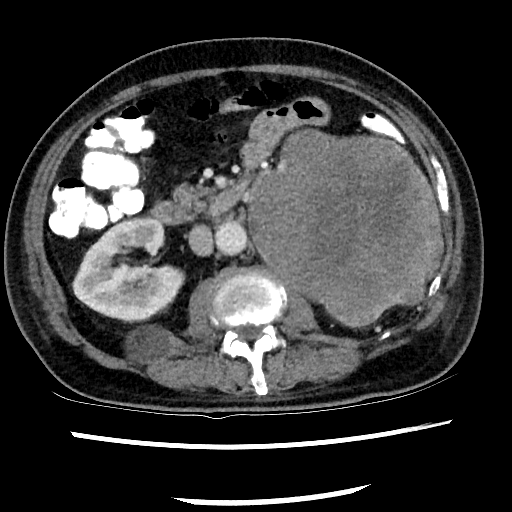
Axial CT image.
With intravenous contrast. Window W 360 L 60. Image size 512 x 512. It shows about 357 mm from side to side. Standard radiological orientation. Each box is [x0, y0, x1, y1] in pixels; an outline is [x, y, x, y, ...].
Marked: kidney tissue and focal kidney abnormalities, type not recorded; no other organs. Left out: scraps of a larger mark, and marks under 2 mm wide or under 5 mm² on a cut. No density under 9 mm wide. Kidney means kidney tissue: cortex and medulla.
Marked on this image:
Right kidney tissue: [71, 217, 187, 325]; the slice crosses its interpolar region. On the left, this cut meets only the abnormality; it joins the kidney tissue on other slices.
The left kidney has an abnormality of 15.0 x 12.7 cm, outline [298, 128, 310, 128, 325, 134, 333, 134, 344, 137, 364, 136, 364, 138, 390, 138, 405, 147, 417, 161, 421, 175, 428, 184, 433, 196, 436, 210, 440, 216, 441, 235, 444, 242, 444, 252, 442, 253, 442, 256, 437, 264, 436, 270, 424, 291, 424, 296, 422, 296, 424, 297, 424, 300, 422, 303, 417, 306, 395, 305, 383, 311, 383, 313, 379, 315, 378, 321, 370, 324, 372, 325, 365, 326, 364, 328, 352, 328, 340, 322, 323, 304, 312, 303, 315, 302, 311, 301, 311, 298, 292, 293, 289, 288, 271, 270, 256, 243, 247, 210, 247, 200, 255, 179, 264, 171, 275, 168, 277, 166, 279, 159, 279, 150, 283, 141, 290, 133]; mean about 50 HU.